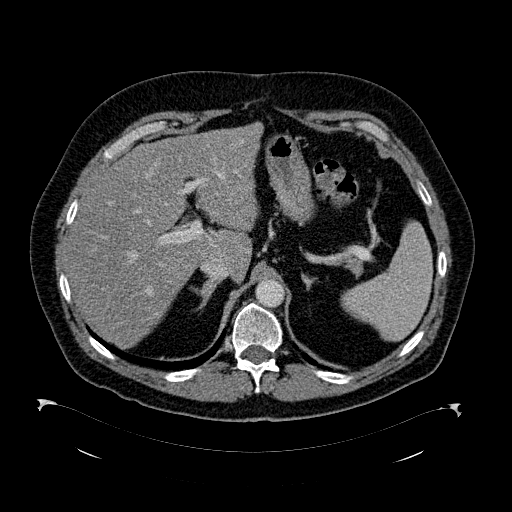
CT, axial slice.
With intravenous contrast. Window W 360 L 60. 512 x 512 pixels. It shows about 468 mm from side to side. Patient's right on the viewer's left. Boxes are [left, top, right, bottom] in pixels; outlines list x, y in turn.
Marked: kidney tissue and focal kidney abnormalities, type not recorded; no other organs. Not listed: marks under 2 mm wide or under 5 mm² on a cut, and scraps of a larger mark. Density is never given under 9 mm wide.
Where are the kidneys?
The slice lies above the level of the kidneys, by less than 3 cm; no kidney tissue is cut.
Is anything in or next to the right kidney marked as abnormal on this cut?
No.
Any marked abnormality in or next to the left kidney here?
No.